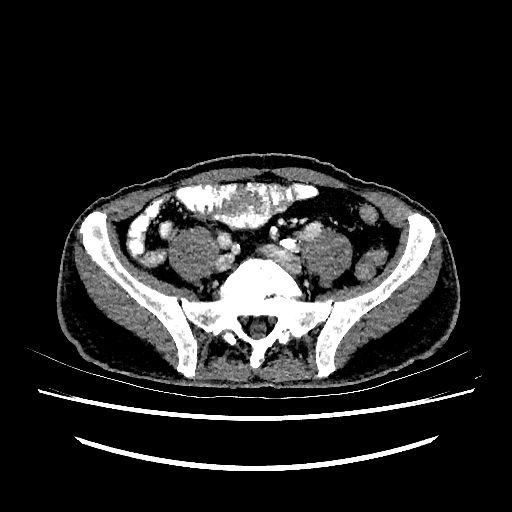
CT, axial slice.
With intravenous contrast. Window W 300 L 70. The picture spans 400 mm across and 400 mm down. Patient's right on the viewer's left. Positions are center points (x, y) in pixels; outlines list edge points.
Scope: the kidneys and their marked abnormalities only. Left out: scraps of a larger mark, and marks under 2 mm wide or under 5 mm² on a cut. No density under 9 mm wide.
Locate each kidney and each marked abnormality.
The slice lies below the level of the kidneys, by roughly 6 cm; no kidney tissue is cut.